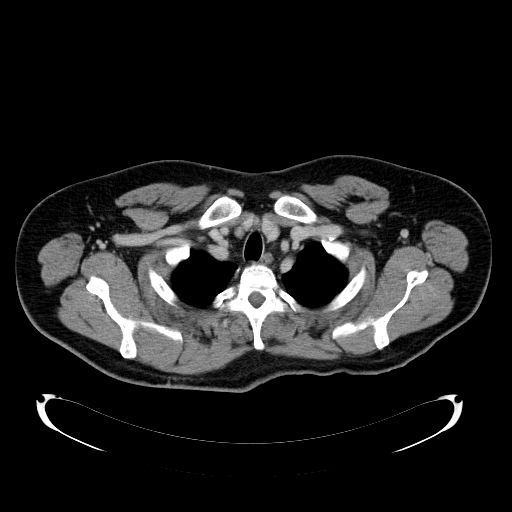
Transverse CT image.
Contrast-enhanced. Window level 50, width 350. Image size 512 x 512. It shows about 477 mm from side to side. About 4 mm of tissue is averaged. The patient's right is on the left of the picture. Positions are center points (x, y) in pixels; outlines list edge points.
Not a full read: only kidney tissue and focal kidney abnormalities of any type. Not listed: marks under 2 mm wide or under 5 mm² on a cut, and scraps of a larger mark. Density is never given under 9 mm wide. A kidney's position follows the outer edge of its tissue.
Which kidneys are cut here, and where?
This slice is roughly 24 cm above the level of the kidneys and shows no kidney.
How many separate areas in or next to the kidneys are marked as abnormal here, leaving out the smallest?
None.